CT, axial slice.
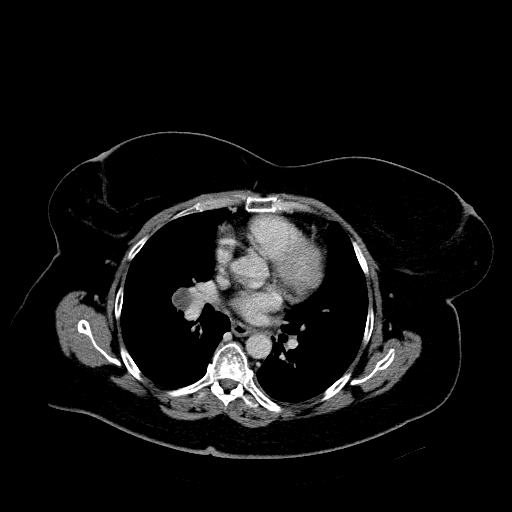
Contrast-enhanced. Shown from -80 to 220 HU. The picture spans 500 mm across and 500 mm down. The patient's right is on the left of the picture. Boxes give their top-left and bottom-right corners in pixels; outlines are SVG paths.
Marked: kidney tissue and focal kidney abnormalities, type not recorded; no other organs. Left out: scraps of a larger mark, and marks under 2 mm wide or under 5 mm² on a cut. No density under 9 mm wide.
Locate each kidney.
This slice is roughly 14 cm above the level of the kidneys and shows no kidney.
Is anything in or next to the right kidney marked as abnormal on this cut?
No.
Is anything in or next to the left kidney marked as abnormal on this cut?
No.